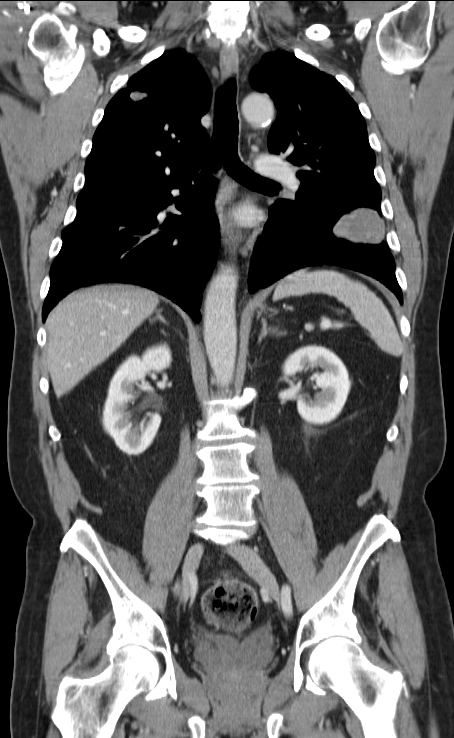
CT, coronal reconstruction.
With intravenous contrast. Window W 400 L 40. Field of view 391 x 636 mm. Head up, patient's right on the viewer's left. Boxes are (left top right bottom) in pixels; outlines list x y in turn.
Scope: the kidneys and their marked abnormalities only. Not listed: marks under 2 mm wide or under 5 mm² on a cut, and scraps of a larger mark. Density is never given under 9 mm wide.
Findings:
Right kidney tissue: outline (159 345 166 345 169 349 169 366 162 371 148 371 144 381 134 388 133 399 126 407 126 410 130 412 132 422 135 426 139 425 141 423 145 424 149 418 149 413 159 414 161 418 160 426 152 444 143 454 137 456 127 455 120 450 116 442 103 426 103 410 105 402 108 397 110 382 119 366 127 358 133 355 141 357 150 348). Left kidney tissue: outline (310 345 326 347 331 350 341 359 346 366 349 374 350 388 345 405 338 416 332 421 325 424 311 424 306 422 299 414 297 409 297 400 299 397 304 397 308 400 312 400 321 390 317 386 316 379 314 375 320 373 322 370 318 367 309 368 299 371 293 377 285 376 283 372 284 362 290 354 300 347).
No focal abnormality is marked in either kidney on this image.